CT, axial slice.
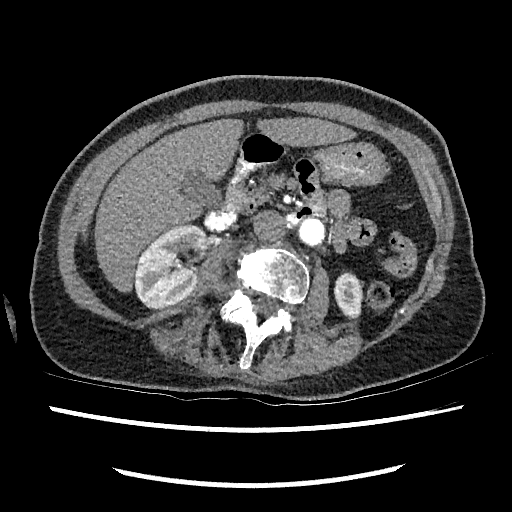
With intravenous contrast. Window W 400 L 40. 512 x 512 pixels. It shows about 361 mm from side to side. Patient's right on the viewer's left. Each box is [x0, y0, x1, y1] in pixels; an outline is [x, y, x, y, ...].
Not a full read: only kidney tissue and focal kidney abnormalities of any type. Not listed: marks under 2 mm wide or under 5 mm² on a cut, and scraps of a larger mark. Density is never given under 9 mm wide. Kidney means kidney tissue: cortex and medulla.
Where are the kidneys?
Right kidney tissue: outline [183, 226, 197, 226, 205, 233, 206, 236, 206, 243, 202, 249, 186, 251, 176, 256, 176, 258, 181, 262, 180, 266, 185, 269, 190, 269, 195, 274, 198, 279, 197, 285, 187, 297, 172, 306, 149, 307, 139, 298, 136, 291, 136, 273, 140, 256, 157, 239, 167, 234, 173, 229], at the level of its middle third. Left kidney tissue: outline [348, 274, 354, 276, 356, 278, 359, 282, 362, 291, 362, 300, 359, 306, 360, 311, 358, 315, 353, 316, 346, 314, 338, 304, 335, 296, 336, 284, 338, 279, 343, 275], cut through its lower third.
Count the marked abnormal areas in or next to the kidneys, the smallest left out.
None.
No focal abnormality is marked in either kidney on this image.